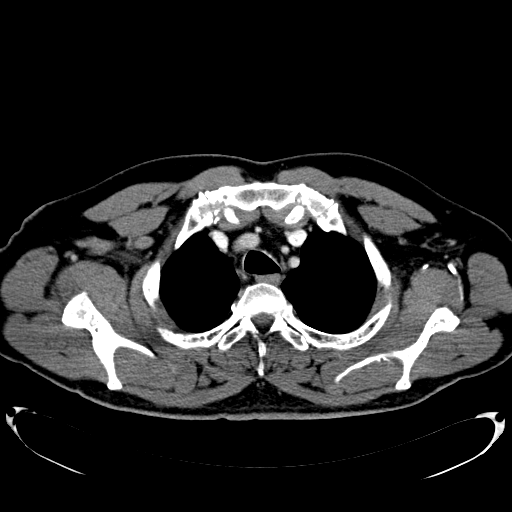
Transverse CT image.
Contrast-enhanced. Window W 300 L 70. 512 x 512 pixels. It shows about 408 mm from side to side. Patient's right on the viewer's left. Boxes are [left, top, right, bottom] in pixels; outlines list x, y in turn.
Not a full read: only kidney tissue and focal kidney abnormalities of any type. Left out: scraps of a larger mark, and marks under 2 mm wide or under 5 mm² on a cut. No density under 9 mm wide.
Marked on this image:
This slice is roughly 27 cm above the level of the kidneys and shows no kidney.